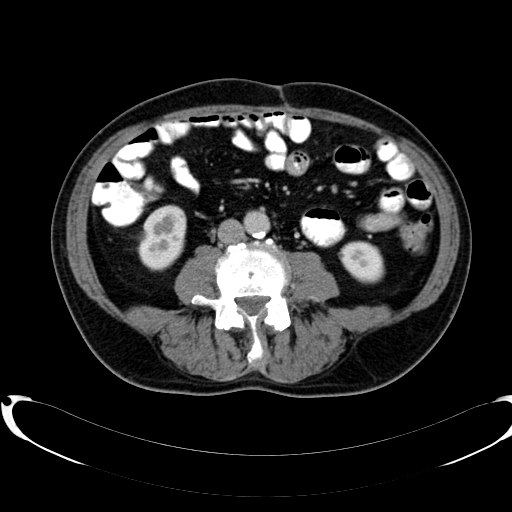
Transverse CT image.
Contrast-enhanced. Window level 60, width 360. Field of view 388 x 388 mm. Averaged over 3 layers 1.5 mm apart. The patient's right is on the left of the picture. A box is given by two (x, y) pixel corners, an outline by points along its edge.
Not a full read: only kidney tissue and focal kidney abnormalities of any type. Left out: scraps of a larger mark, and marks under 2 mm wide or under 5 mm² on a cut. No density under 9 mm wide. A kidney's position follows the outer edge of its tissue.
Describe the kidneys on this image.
Right kidney tissue: (138, 204)-(188, 273); the slice crosses its lower pole. Left kidney tissue: (339, 239)-(386, 284), at the level of its lower pole.
Focal abnormality of the right kidney, at (138, 231)-(147, 241); seen only at its margin on this cut. Focal abnormality of the left kidney, at (338, 252)-(345, 259); smaller than 5 mm in this plane.